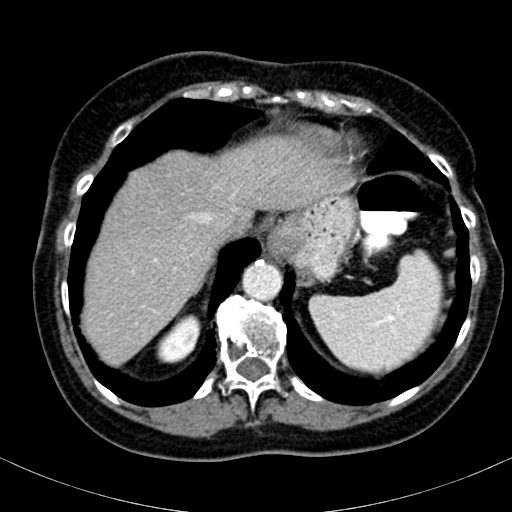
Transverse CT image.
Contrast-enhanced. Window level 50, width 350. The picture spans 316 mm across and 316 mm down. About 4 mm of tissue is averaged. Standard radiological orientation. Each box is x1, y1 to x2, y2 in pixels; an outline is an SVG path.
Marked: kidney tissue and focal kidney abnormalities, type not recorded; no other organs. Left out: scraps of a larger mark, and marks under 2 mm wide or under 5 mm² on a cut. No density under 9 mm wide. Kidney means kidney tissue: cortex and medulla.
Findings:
Right kidney x1=157 y1=316 x2=201 y2=363, cut through its upper pole. No left kidney on this image.
No focal abnormality is marked in the right kidney on this image.